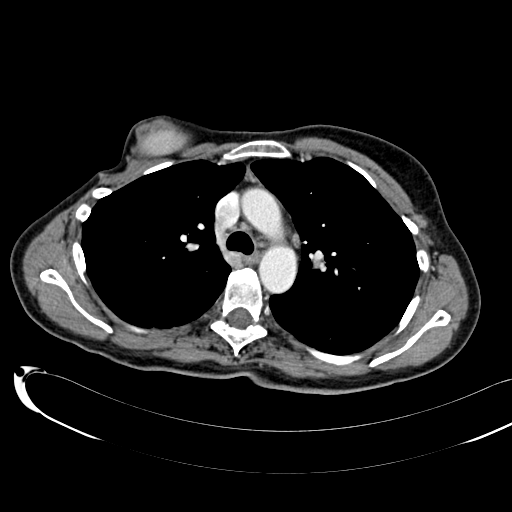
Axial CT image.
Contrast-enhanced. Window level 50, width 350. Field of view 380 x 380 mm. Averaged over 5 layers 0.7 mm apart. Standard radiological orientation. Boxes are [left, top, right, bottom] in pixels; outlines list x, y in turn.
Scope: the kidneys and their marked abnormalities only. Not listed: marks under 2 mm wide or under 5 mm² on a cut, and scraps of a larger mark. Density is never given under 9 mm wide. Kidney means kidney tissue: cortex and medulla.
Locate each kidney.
This slice is about 16 cm above the level of the kidneys and shows no kidney.
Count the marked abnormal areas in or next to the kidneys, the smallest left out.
None.